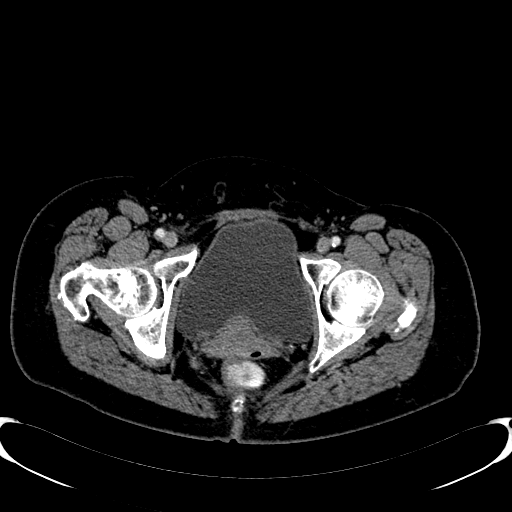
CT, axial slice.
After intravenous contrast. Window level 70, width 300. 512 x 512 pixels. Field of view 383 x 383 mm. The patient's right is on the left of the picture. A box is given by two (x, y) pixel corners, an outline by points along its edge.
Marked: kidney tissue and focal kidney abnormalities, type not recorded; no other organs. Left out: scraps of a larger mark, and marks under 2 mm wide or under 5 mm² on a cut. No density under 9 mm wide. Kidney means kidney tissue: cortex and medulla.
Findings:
No kidney is on this slice, which lies roughly 16 cm below the level of the kidneys.